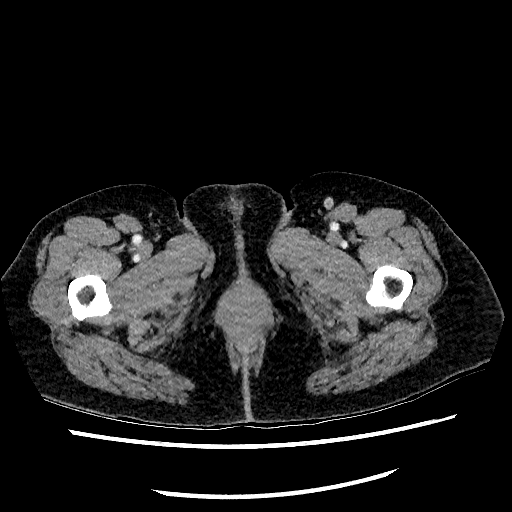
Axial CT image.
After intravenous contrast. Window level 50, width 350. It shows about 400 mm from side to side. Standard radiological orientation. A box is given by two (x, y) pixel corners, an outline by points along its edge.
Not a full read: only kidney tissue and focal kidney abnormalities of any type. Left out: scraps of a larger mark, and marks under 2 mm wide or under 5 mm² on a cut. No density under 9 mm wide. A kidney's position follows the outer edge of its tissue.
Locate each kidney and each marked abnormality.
The slice lies below the level of the kidneys, by about 21 cm; no kidney tissue is cut.